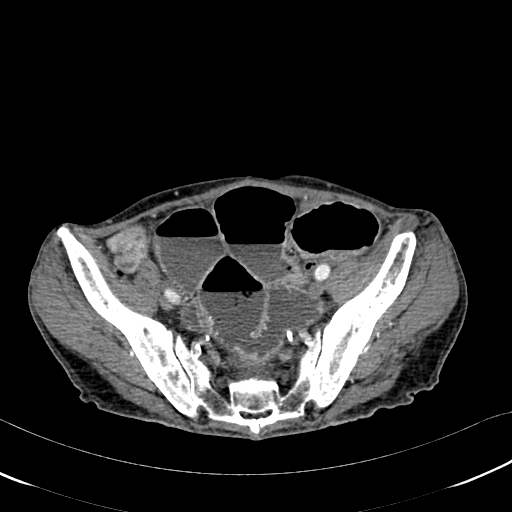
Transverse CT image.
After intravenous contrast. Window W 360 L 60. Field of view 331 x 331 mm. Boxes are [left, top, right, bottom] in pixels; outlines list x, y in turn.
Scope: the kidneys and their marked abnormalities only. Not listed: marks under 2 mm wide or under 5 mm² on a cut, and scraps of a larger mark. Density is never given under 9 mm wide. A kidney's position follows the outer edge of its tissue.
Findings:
This slice is about 13 cm below the level of the kidneys and shows no kidney.